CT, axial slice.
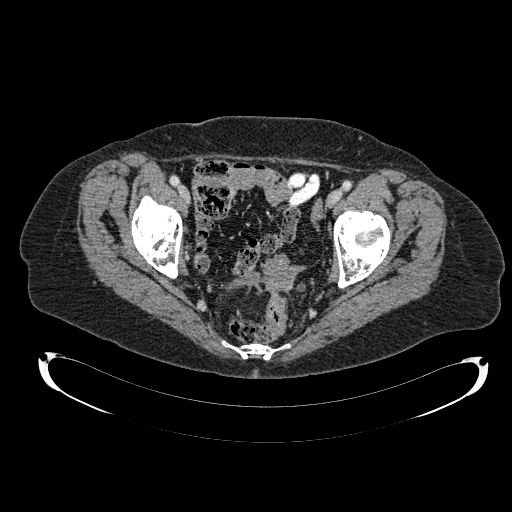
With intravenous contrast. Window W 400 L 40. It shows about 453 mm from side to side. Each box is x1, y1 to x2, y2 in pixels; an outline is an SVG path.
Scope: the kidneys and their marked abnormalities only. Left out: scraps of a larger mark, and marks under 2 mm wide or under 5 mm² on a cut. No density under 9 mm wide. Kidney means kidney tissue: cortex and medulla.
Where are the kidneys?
This slice is about 13 cm below the level of the kidneys and shows no kidney.
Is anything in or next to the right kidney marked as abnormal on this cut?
No.
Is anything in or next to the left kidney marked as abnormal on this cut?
No.